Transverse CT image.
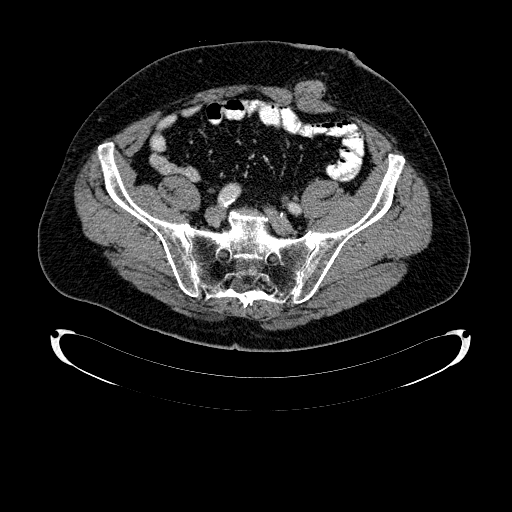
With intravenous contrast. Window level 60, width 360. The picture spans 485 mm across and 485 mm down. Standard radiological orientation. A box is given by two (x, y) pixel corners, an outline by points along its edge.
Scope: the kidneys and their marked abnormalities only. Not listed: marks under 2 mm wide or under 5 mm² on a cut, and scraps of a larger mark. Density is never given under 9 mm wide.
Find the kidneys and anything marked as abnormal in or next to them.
This slice is roughly 8 cm below the level of the kidneys and shows no kidney.